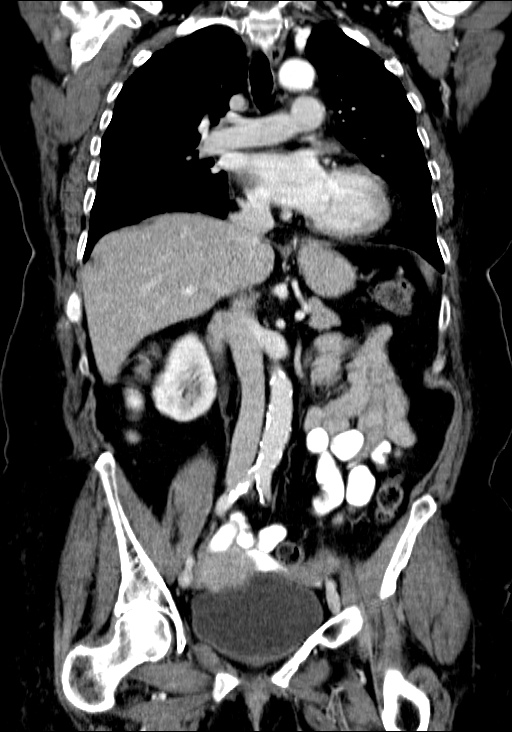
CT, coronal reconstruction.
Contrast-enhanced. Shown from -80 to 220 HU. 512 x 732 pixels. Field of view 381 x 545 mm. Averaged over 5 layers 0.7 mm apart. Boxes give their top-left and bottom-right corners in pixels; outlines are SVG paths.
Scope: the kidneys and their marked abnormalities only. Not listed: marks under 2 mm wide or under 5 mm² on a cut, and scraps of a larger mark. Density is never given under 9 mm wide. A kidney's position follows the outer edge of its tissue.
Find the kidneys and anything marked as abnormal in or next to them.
Right kidney x1=151 y1=333 x2=218 y2=424. No left kidney on this image.
The right kidney shows no marked abnormality here.